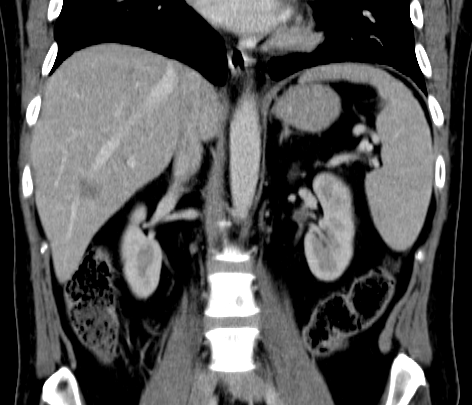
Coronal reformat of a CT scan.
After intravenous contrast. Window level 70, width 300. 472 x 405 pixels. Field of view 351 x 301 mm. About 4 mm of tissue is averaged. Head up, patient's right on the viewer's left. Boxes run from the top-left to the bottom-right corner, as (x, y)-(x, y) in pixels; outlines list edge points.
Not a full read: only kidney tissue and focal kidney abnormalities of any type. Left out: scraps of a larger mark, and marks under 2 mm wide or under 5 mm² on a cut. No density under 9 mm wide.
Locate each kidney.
Right kidney (119, 204)-(165, 301). Left kidney (302, 171)-(357, 284).
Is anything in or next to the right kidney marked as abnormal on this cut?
No. The right kidney shows no marked abnormality here.
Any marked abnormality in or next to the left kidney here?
No. The left kidney shows no marked abnormality here.